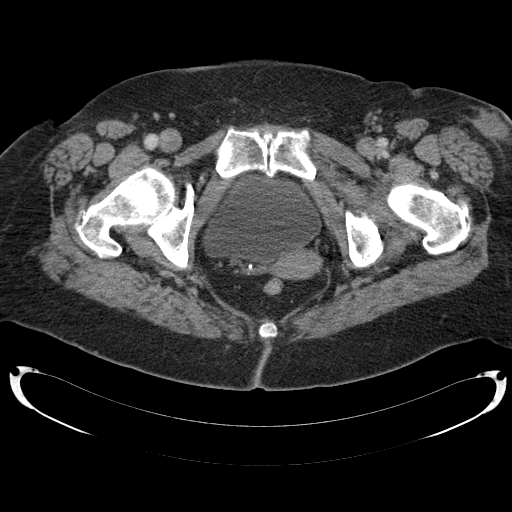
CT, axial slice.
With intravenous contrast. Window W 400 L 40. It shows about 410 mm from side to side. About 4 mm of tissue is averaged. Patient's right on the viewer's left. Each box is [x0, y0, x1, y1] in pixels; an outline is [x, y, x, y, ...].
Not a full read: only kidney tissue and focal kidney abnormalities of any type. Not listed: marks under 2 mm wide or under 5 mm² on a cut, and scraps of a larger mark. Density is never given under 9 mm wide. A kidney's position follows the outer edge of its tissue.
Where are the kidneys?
This slice is about 17 cm below the level of the kidney and shows no kidney.
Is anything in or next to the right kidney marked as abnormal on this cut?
No.
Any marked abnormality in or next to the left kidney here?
No.